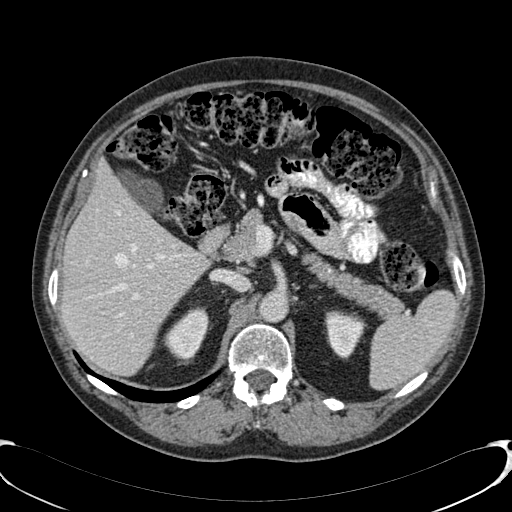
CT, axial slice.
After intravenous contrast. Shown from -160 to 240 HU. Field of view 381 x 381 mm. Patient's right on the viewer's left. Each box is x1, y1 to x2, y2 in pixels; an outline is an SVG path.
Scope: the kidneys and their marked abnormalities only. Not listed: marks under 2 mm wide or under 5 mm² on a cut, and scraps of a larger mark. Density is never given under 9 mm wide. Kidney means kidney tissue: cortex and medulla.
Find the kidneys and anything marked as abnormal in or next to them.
Right kidney x1=163 y1=308 x2=210 y2=359, at the level of its upper pole. Left kidney x1=325 y1=311 x2=365 y2=359, at the level of its upper pole.
No lesion is recorded in either kidney on this cut.